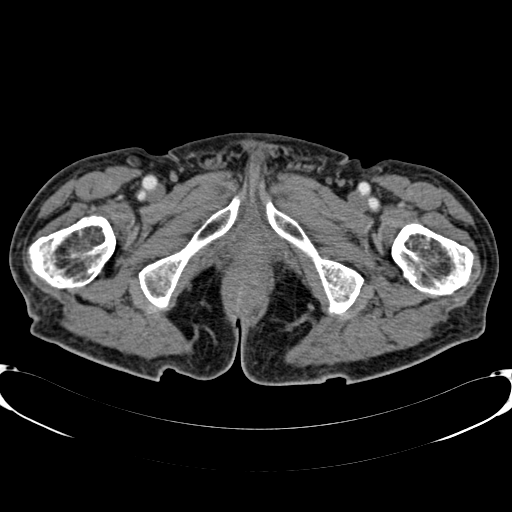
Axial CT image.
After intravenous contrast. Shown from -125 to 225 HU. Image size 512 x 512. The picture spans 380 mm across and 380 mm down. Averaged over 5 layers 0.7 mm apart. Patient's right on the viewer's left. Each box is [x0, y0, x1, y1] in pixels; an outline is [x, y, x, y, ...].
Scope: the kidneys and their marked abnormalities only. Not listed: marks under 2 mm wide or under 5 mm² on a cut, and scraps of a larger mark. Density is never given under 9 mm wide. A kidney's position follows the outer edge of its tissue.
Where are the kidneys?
The slice lies below the level of the kidneys, by about 24 cm; no kidney tissue is cut.
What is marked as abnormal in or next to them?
None.